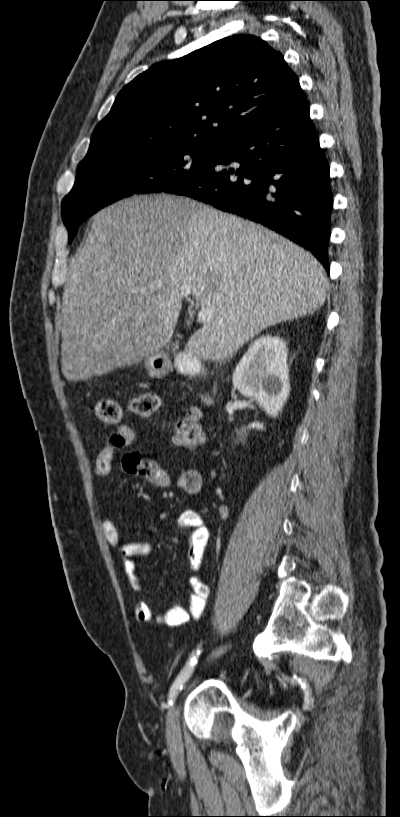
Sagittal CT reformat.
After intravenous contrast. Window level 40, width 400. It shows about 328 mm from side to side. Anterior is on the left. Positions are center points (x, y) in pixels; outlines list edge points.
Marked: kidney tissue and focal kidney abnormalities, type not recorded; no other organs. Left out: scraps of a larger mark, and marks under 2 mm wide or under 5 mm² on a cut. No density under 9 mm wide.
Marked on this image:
Right kidney tissue: outline (262, 335) (277, 336) (283, 342) (285, 342) (286, 347) (287, 373) (290, 375) (289, 395) (287, 396) (284, 404) (278, 413) (275, 415) (270, 415) (267, 413) (259, 406) (256, 401) (243, 397) (238, 391) (239, 389) (234, 386) (233, 382) (233, 375) (237, 364) (249, 350) (253, 342) (255, 342).
- 1.8 x 1.8 cm focal lesion of the right kidney, posterior part, outline (266, 375) (276, 375) (283, 381) (282, 390) (278, 395) (270, 396) (263, 392) (261, 387) (263, 378); attenuation near 15 HU, near water density.